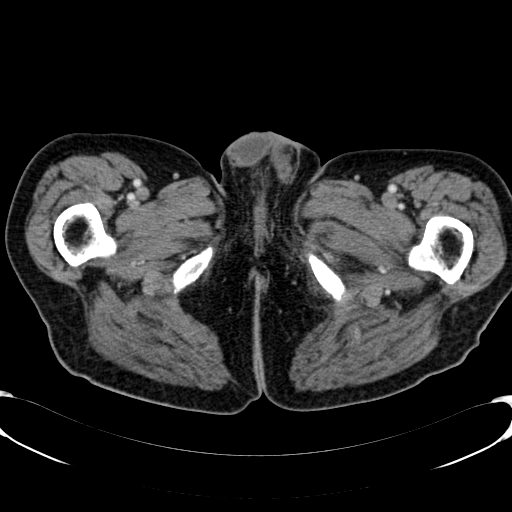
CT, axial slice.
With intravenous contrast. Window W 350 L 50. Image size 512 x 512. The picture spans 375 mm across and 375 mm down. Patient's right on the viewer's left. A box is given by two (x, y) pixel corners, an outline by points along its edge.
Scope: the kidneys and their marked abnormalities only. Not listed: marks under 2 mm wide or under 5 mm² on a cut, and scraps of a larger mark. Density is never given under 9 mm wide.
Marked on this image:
The slice lies below the level of the kidneys, by roughly 24 cm; no kidney tissue is cut.